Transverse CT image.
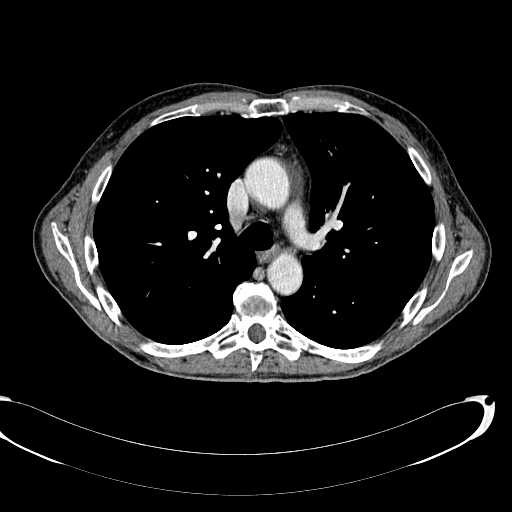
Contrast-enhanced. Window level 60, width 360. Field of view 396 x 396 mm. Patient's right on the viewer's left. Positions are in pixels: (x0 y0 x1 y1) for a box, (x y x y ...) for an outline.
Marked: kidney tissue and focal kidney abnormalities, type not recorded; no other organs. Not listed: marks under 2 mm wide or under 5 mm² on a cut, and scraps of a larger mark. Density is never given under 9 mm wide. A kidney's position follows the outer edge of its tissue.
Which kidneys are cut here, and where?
This slice is roughly 16 cm above the level of the kidney and shows no kidney.
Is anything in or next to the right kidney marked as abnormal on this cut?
No.
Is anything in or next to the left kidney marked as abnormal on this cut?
No.